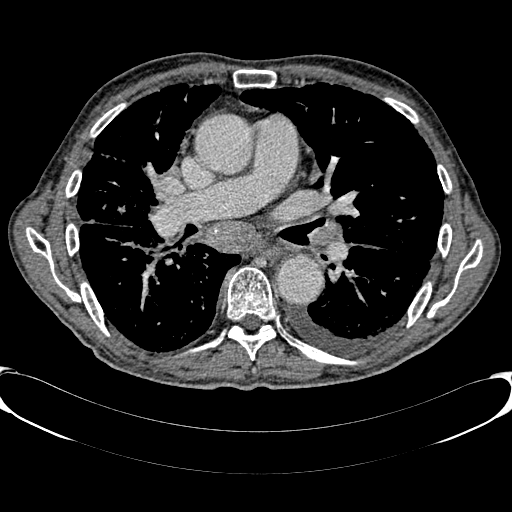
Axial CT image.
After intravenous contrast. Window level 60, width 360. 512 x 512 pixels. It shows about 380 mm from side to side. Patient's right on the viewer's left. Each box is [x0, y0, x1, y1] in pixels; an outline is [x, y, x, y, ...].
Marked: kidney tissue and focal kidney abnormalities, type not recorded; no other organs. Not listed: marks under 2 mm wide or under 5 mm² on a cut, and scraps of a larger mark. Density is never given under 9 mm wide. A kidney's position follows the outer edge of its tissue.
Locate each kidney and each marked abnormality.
The slice lies above the level of the kidneys, by roughly 13 cm; no kidney tissue is cut.